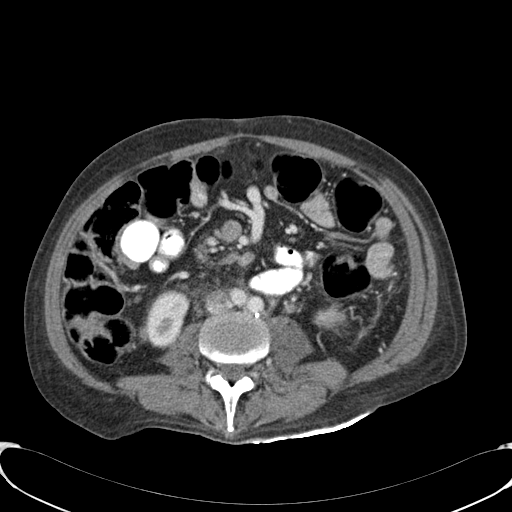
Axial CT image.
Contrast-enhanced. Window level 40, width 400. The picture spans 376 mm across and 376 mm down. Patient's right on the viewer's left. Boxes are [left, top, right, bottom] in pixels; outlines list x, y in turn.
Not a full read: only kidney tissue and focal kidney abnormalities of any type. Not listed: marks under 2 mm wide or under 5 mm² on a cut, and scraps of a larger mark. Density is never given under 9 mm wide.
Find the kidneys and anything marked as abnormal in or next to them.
The right renal parenchyma is at [145, 290, 190, 350], cut through its lower pole. Left kidney tissue: [315, 309, 345, 329], cut through its lower pole.
No focal abnormality is marked in either kidney on this image.